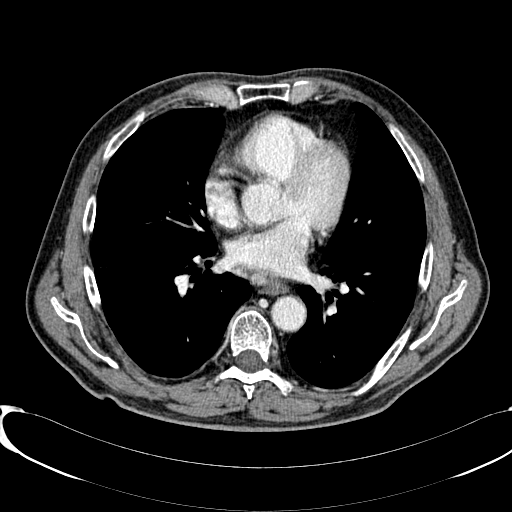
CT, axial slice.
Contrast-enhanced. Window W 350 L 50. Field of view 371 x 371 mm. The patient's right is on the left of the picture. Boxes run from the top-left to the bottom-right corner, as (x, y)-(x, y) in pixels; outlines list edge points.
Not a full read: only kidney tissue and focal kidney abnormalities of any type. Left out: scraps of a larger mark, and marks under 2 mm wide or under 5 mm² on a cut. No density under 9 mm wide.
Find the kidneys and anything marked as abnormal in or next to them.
This slice is roughly 11 cm above the level of the kidneys and shows no kidney.